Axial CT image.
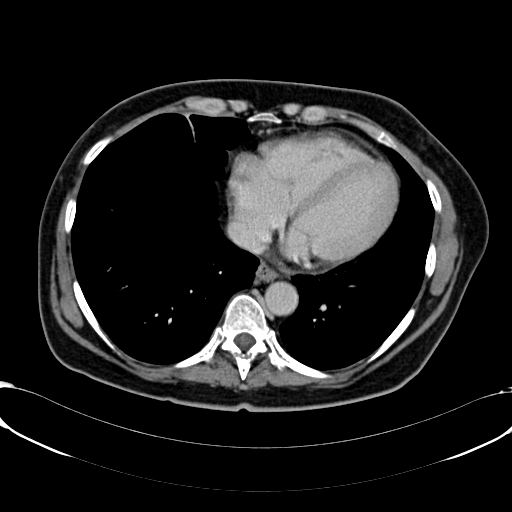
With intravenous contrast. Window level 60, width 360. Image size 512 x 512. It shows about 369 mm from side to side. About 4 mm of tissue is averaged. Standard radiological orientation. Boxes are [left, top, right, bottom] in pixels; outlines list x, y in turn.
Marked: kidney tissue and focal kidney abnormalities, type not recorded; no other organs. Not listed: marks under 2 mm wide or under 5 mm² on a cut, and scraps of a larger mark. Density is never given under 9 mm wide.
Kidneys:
This slice is about 7 cm above the level of the kidneys and shows no kidney.